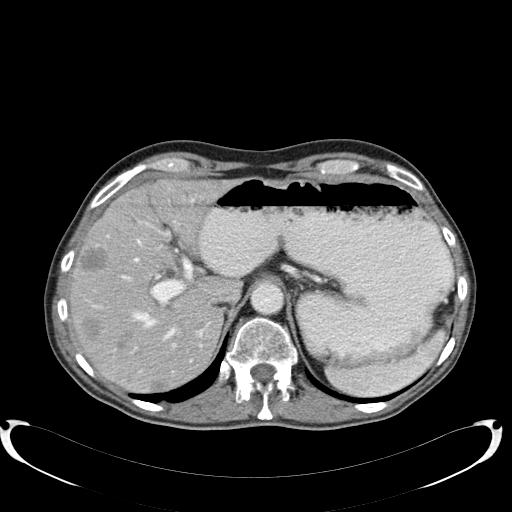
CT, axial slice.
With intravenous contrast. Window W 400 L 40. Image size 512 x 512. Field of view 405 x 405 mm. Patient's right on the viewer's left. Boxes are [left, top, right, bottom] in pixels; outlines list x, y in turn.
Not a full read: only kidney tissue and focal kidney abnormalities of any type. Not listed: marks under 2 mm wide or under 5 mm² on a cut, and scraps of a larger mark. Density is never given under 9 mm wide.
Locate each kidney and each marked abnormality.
This slice is about 3 cm above the level of the kidney and shows no kidney.